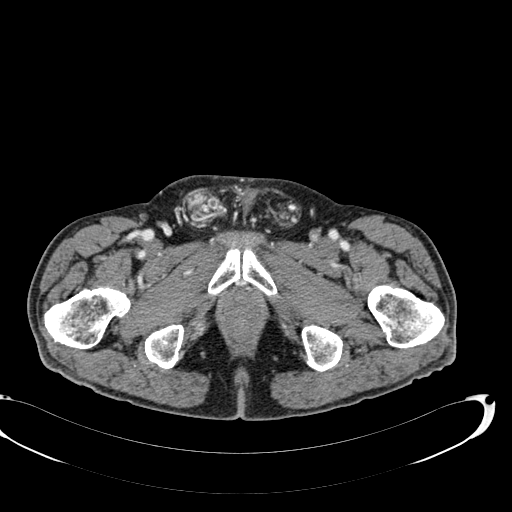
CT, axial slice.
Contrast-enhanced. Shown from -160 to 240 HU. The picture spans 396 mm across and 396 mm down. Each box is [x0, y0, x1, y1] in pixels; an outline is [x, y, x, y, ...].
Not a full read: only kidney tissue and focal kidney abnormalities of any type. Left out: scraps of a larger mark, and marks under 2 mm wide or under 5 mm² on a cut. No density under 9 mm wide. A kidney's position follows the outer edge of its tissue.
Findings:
The slice lies below the level of the kidney, by about 20 cm; no kidney tissue is cut.